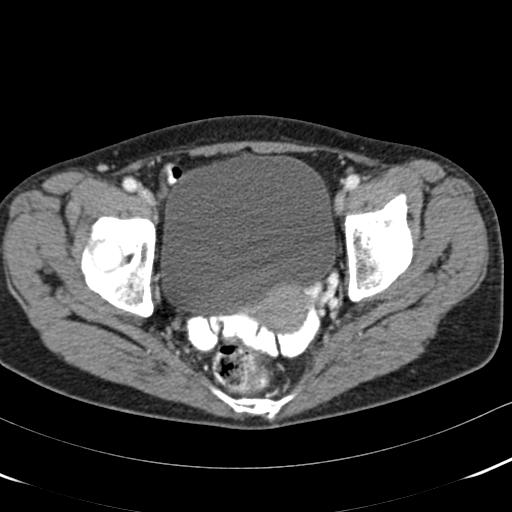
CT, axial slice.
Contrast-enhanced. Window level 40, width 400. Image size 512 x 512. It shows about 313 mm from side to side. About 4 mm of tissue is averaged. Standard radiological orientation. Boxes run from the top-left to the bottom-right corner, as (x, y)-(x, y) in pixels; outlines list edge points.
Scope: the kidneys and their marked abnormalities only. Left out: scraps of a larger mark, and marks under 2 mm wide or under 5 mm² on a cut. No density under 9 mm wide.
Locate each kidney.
This slice is roughly 15 cm below the level of the kidneys and shows no kidney.
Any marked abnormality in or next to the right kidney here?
No.
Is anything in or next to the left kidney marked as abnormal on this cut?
No.